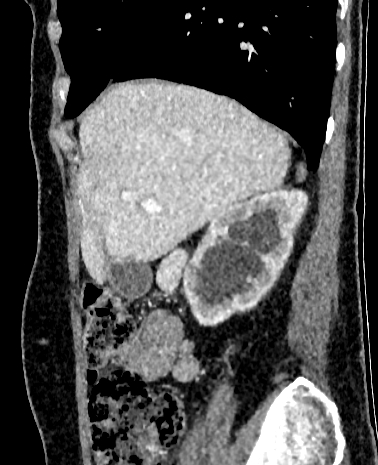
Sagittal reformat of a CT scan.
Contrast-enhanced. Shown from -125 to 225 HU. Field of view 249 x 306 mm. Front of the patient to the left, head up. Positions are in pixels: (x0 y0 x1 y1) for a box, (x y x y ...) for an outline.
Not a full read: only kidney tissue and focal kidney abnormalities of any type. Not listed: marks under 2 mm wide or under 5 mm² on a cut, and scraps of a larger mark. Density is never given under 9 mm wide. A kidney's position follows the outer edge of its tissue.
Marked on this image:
Right kidney tissue: (181 187 310 329).
The right kidney shows no marked lesion here.